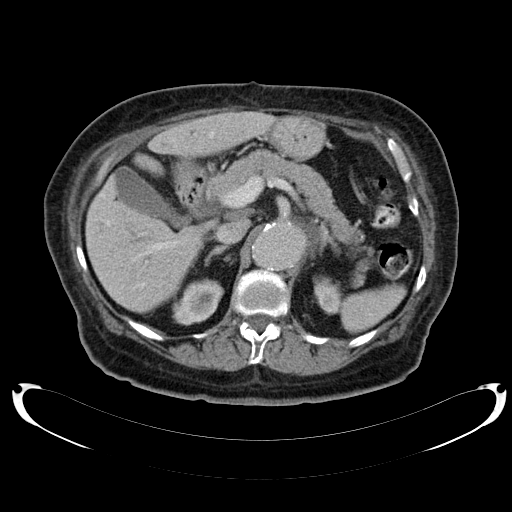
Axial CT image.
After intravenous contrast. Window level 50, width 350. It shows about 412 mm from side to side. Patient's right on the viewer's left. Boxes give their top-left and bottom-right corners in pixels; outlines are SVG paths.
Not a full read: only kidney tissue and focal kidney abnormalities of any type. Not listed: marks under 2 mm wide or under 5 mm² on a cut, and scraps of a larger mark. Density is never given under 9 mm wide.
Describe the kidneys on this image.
Right kidney tissue: outline M205 280L215 281L219 283L222 288V295L219 303L217 304L215 312L203 322L191 324H180L176 322L173 317L174 304L179 301V299L183 295L185 288L190 283L202 282Z; the slice crosses its upper pole. Left kidney tissue: outline M322 276L329 278L333 284L337 286L339 294L341 295V303L339 304L338 307V313H333L332 314L323 311L321 307L319 306L316 296L314 295V281L317 278Z; the slice crosses its upper pole.
Focal abnormality of the right kidney, 1.1 x 1.0 cm, at x1=199 y1=291 x2=214 y2=305; average density 35 HU, hypodense to the adjacent parenchyma (100 HU).